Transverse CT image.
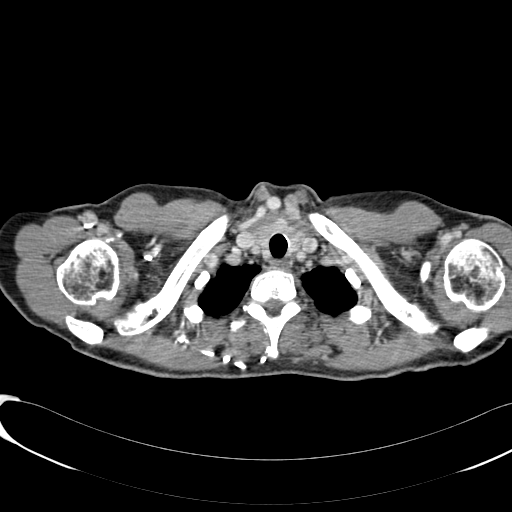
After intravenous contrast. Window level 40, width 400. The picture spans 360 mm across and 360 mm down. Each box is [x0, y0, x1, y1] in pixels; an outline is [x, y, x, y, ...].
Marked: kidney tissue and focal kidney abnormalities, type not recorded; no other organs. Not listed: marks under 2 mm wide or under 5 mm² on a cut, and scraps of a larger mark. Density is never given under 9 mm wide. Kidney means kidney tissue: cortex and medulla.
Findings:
This slice is about 24 cm above the level of the kidneys and shows no kidney.